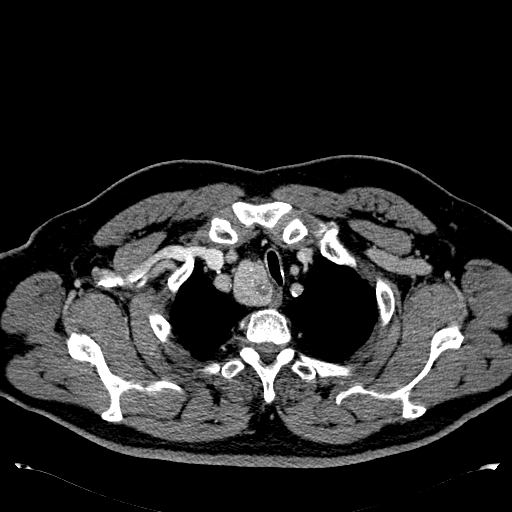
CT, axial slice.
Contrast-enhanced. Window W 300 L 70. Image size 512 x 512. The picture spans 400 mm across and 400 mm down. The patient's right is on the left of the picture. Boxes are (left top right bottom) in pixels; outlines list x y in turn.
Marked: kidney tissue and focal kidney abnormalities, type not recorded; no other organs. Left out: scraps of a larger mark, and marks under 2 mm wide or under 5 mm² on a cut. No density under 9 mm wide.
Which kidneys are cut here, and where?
This slice is roughly 25 cm above the level of the kidneys and shows no kidney.
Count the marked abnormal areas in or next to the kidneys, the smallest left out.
None.